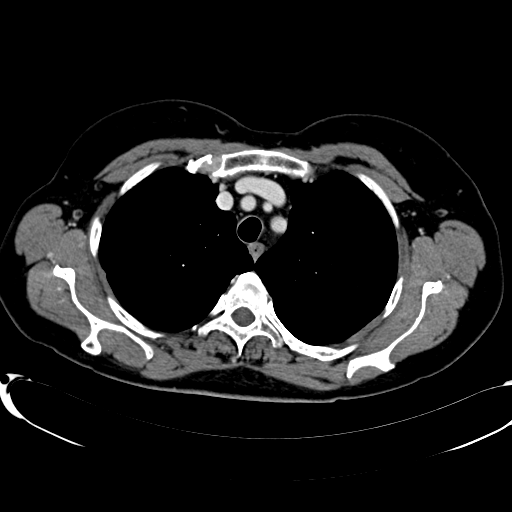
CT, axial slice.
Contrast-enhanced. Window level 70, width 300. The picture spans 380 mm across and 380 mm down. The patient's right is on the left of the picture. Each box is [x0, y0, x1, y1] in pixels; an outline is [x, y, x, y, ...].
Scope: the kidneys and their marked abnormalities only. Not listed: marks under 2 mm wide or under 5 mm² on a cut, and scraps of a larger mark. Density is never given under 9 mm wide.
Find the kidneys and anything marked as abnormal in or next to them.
The slice lies above the level of the kidneys, by roughly 24 cm; no kidney tissue is cut.